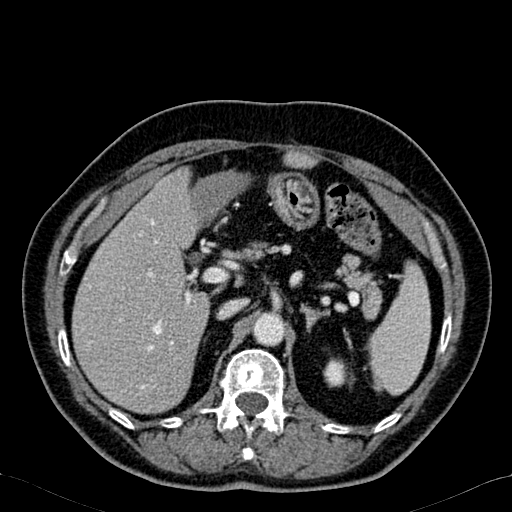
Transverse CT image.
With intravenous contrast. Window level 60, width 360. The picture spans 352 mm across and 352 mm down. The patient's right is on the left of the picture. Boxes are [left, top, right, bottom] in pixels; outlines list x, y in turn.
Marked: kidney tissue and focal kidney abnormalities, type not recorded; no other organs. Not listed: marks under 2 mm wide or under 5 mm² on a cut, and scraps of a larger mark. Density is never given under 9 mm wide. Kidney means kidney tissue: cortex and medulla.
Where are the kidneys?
The right kidney is not seen on this cut. Left kidney [323, 359, 347, 385], at the level of its upper third.
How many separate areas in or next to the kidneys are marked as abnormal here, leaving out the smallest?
None.
No focal abnormality is marked in the left kidney on this image.